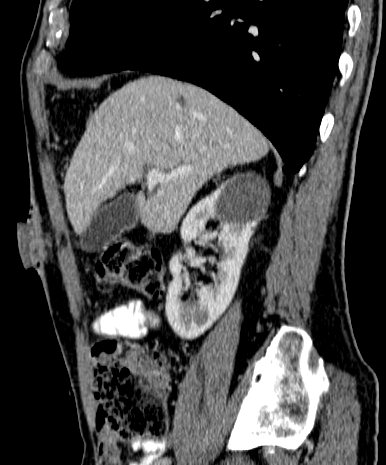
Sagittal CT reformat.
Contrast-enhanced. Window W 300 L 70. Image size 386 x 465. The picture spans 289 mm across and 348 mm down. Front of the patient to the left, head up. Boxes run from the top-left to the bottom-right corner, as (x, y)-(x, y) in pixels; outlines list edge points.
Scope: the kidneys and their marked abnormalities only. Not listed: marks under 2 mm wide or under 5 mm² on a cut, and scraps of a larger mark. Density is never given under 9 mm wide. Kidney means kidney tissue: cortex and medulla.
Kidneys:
Right kidney tissue: in two parts, outline (264, 212) (265, 215) (261, 218) (263, 224) (256, 226) (251, 240) (249, 242) (248, 253) (245, 256) (243, 266) (240, 270) (240, 275) (237, 280) (236, 291) (235, 294) (232, 296) (232, 299) (224, 311) (213, 322) (212, 325) (206, 329) (199, 337) (195, 339) (181, 339) (172, 329) (171, 324) (167, 319) (165, 311) (165, 301) (167, 298) (169, 283) (173, 280) (171, 271) (171, 263) (173, 259) (175, 257) (181, 257) (181, 271) (185, 273) (188, 277) (188, 289) (183, 296) (184, 298) (187, 301) (188, 299) (195, 299) (197, 297) (197, 289) (200, 285) (206, 285) (210, 283) (212, 281) (213, 273) (217, 270) (216, 263) (219, 259) (221, 250) (221, 244) (219, 241) (220, 225) (224, 222) (233, 222) (235, 224) (247, 222) (249, 220) (256, 218) and outline (220, 186) (223, 186) (224, 190) (216, 206) (217, 221) (209, 223) (205, 228) (205, 229) (208, 231) (208, 238) (204, 242) (201, 242) (199, 239) (185, 239) (181, 234) (181, 229) (183, 227) (184, 219) (191, 208) (201, 199) (210, 196) (211, 195) (209, 193) (211, 193).
| Finding | Site and notes | Size | Density | Location |
|---|---|---|---|---|
| lesion, right kidney | lower pole | 12 mm | about 60 HU inside, darker than the nearby kidney tissue (about 130 HU) | (194, 308)-(209, 326) |
| lesion, right kidney | posterior upper pole | 46 mm | about 35 HU inside, darker than the nearby kidney tissue (about 115 HU) | outline (250, 172) (262, 178) (268, 188) (269, 197) (264, 213) (251, 221) (238, 225) (233, 223) (222, 223) (218, 221) (216, 218) (216, 205) (224, 189) (224, 188) (220, 183) (236, 174) (247, 174) |